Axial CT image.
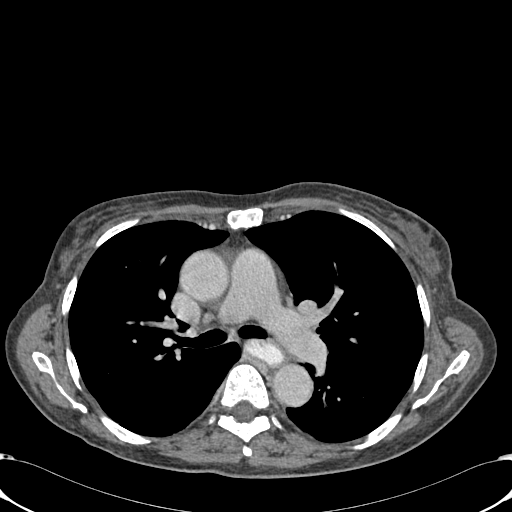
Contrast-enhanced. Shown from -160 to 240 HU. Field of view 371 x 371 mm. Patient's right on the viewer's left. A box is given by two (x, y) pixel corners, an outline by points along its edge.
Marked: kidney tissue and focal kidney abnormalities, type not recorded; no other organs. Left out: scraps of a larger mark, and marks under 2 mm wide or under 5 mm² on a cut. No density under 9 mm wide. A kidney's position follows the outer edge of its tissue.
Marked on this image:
This slice is about 19 cm above the level of the kidneys and shows no kidney.